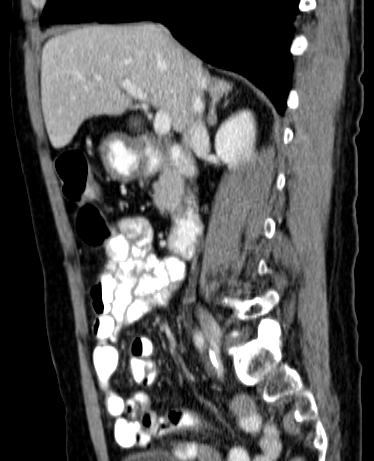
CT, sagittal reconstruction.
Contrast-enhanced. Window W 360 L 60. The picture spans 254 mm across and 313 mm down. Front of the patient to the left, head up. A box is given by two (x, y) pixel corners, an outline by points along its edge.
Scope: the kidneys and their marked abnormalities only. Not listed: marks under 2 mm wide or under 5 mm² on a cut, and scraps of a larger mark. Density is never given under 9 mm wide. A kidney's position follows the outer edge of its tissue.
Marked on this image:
Right kidney (212, 110)-(259, 166).
No focal abnormality is recorded in the right kidney on this cut.